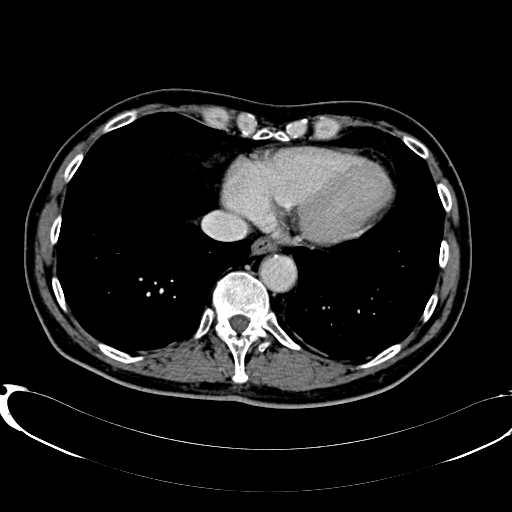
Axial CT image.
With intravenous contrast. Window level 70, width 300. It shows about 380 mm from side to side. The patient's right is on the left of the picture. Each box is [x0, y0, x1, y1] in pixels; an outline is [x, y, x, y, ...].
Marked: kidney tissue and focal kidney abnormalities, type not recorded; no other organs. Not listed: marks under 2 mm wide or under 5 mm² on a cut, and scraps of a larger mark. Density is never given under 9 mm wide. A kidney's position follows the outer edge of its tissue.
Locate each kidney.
The slice lies above the level of the kidney, by about 10 cm; no kidney tissue is cut.
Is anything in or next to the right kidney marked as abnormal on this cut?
No.
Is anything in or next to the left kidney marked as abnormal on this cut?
No.